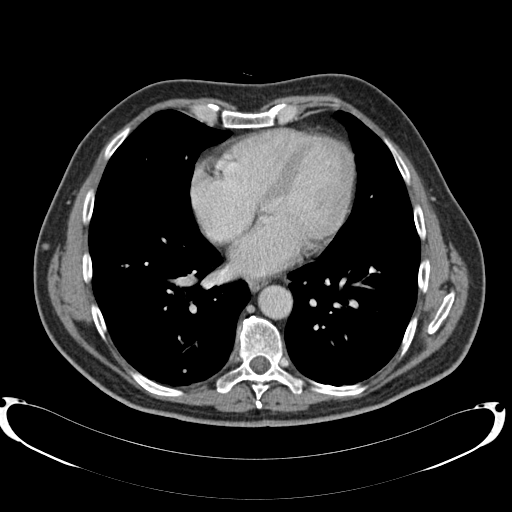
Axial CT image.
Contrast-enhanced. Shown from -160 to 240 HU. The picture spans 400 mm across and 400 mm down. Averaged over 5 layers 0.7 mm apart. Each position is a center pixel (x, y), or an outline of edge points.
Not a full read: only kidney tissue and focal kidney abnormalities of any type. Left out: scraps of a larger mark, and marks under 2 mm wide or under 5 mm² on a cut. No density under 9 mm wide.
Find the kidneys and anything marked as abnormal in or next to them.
This slice is about 8 cm above the level of the kidneys and shows no kidney.